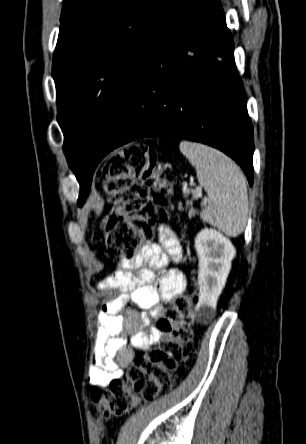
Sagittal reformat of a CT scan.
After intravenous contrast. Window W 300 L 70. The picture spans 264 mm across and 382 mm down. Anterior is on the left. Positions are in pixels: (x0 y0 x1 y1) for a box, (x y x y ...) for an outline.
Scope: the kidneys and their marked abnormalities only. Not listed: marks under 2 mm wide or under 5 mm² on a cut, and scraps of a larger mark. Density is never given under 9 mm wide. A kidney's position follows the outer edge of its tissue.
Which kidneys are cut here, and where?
Left kidney tissue: (193 226 237 312).
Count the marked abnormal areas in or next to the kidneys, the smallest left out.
One.
The left kidney has a focal lesion of 21 mm, lower pole, at (193 304 218 327); attenuation near 15 HU, near water density.